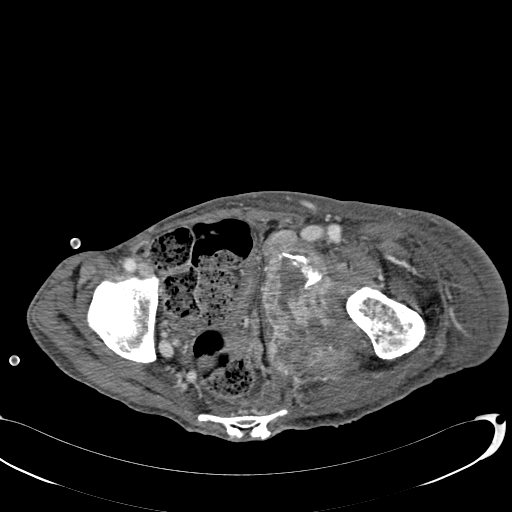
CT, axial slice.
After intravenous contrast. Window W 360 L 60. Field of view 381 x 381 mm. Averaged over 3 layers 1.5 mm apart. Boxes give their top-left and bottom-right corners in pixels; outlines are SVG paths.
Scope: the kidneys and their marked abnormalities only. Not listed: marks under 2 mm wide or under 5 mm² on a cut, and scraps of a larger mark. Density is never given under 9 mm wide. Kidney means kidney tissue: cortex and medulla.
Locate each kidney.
This slice is about 10 cm below the level of the kidney and shows no kidney.
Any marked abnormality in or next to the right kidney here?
No.
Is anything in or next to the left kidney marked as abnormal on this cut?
No.